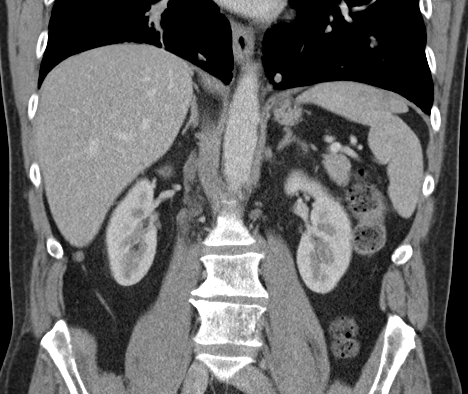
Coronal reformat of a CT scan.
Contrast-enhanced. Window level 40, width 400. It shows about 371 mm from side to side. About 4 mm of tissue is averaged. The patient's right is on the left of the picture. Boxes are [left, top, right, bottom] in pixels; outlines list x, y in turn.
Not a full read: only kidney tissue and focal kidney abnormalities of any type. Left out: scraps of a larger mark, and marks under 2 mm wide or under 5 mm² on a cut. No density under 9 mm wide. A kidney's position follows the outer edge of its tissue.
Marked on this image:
The right renal parenchyma is at [103, 177, 159, 288]. Left kidney [282, 168, 355, 295].
No focal abnormality is marked in the left kidney on this image.